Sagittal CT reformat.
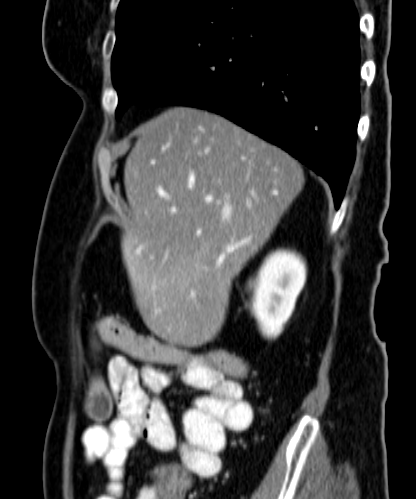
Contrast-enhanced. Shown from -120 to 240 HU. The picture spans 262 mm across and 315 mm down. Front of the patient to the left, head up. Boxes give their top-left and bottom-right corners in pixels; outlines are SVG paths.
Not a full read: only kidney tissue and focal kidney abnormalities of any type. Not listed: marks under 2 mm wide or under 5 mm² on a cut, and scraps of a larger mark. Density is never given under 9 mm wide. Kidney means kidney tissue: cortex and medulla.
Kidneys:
Right kidney x1=252 y1=250 x2=307 y2=337.
No focal abnormality is marked in the right kidney on this image.